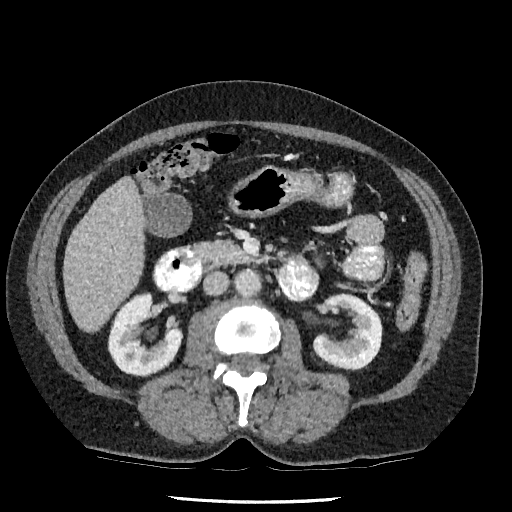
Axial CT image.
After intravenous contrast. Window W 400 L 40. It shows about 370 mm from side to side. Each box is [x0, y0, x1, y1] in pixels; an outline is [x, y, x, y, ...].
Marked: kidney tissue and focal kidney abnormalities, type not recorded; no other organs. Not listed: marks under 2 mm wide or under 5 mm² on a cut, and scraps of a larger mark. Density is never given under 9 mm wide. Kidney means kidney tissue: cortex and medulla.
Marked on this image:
Right kidney tissue: outline [149, 295, 152, 296, 152, 301, 149, 305, 149, 315, 143, 321, 139, 322, 139, 331, 136, 337, 138, 343, 143, 349, 147, 350, 150, 350, 157, 345, 164, 345, 166, 334, 172, 330, 179, 330, 181, 332, 180, 344, 174, 359, 162, 370, 155, 371, 153, 373, 150, 373, 149, 375, 130, 374, 122, 370, 114, 362, 109, 350, 110, 333, 113, 329, 114, 322, 122, 309, 132, 300, 135, 300, 141, 296]; the slice crosses its middle third. Left kidney tissue: outline [339, 294, 354, 296, 357, 299, 363, 301, 370, 309, 376, 312, 382, 325, 382, 339, 378, 353, 369, 363, 363, 367, 356, 369, 337, 366, 324, 359, 314, 349, 314, 339, 315, 340, 319, 336, 323, 336, 328, 342, 335, 346, 338, 346, 342, 344, 348, 344, 357, 334, 357, 330, 353, 325, 353, 320, 345, 310, 336, 307, 326, 306, 324, 304, 324, 301, 329, 300, 331, 297], at the level of its middle third.
No focal abnormality is marked in either kidney on this image.